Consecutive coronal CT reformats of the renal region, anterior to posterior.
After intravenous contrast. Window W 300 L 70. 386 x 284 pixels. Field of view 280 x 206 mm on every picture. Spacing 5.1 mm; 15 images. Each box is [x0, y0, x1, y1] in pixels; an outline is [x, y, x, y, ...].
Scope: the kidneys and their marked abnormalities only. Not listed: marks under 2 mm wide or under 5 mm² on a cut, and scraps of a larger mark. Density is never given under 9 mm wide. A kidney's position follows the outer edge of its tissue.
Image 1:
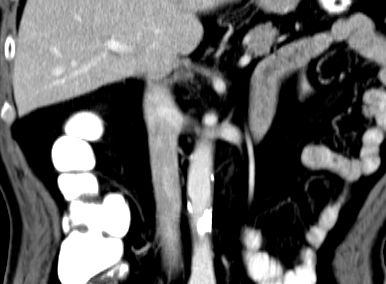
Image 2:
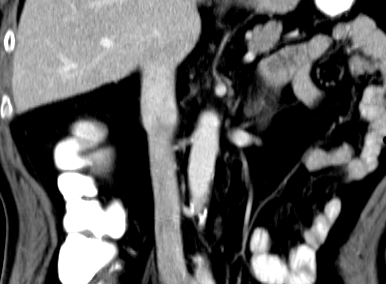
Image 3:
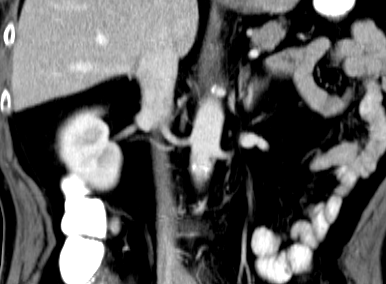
Right kidney: first seen on image 2. Images 1 to 3: no focal abnormality recorded.
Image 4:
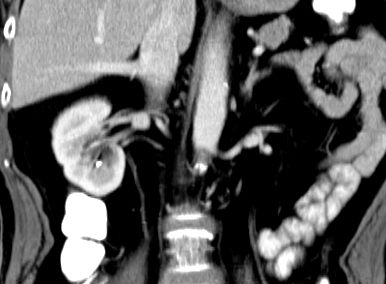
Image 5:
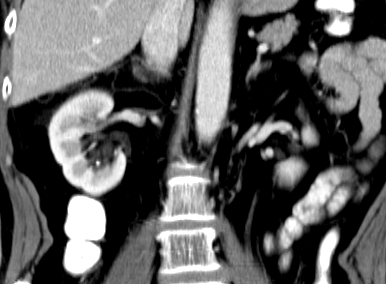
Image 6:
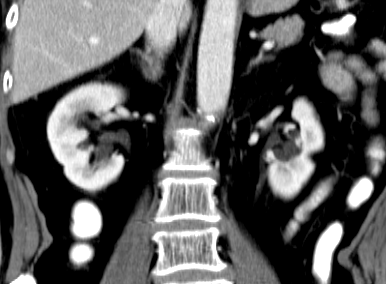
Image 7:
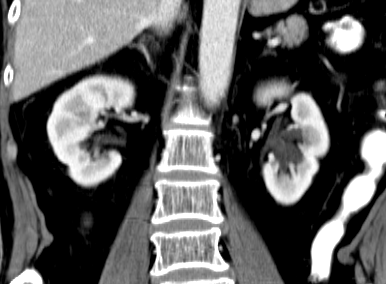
The left kidney comes into view on image 5. Image 4: right kidney [51, 99, 127, 198]. Images 4 to 7: no focal abnormality recorded.
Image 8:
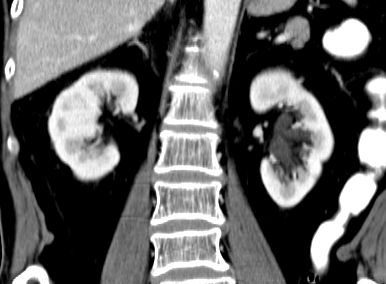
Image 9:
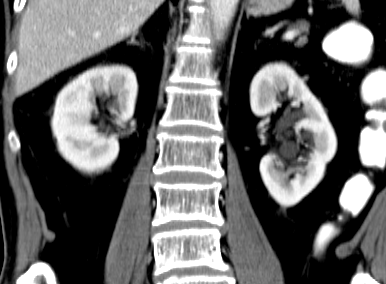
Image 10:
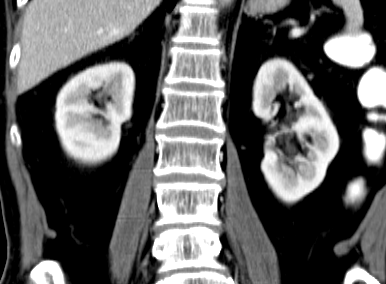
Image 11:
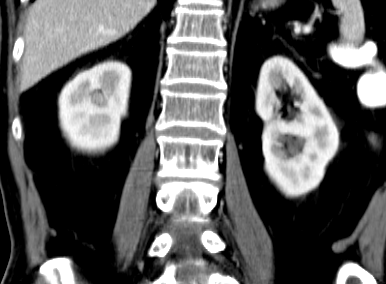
On image 11, right kidney [57, 56, 133, 155] and left kidney [254, 54, 341, 199]. Images 8 to 11: no focal abnormality recorded.
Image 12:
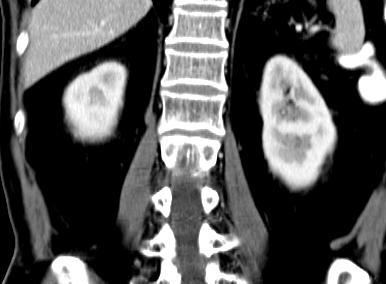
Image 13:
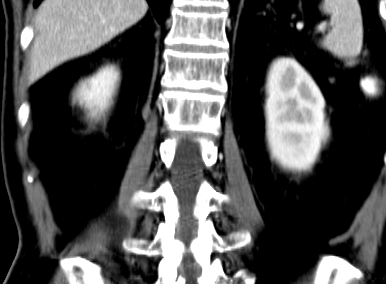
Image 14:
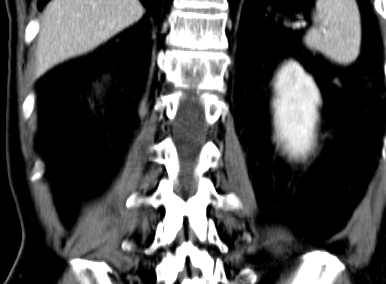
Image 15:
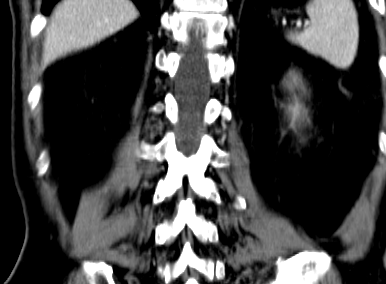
Image 12: right kidney [62, 59, 128, 144] and left kidney [258, 53, 339, 190]. No focal abnormality is marked on images 12 to 15. The right kidney ends on image 13. Left kidney: last seen on image 15.
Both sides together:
The right kidney measures about 10.5 cm from pole to pole (tissue volume about 130 mL), with no marked focal abnormalities.
The left kidney measures about 11.5 cm from pole to pole (tissue volume about 130 mL), with no marked focal abnormalities.